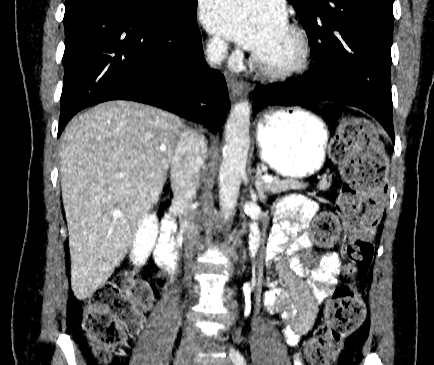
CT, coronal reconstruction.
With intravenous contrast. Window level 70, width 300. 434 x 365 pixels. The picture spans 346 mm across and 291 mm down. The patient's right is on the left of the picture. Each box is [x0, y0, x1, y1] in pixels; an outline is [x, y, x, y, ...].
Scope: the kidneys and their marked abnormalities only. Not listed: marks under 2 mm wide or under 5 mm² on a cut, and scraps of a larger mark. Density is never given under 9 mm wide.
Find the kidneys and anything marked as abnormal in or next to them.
The right renal parenchyma is at [128, 213, 161, 268]. The left kidney is not seen on this cut.
No lesion is recorded in the right kidney on this cut.